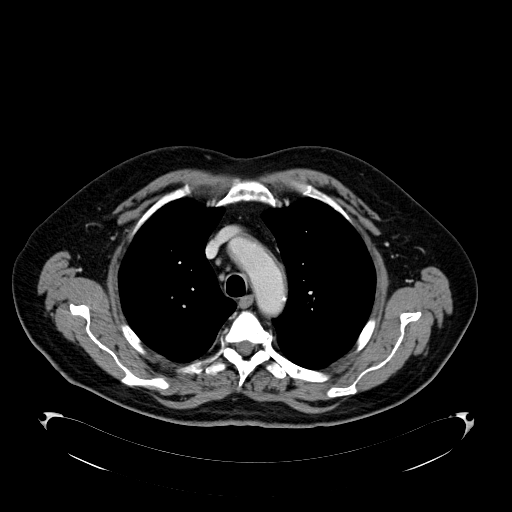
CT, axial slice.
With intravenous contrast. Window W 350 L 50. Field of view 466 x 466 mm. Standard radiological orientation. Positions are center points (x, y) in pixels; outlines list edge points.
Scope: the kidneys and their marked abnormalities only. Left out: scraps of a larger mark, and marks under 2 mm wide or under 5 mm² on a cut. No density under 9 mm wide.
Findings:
The slice lies above the level of the kidneys, by roughly 24 cm; no kidney tissue is cut.